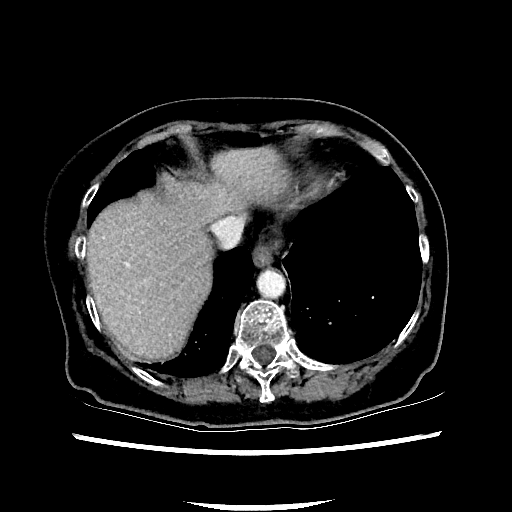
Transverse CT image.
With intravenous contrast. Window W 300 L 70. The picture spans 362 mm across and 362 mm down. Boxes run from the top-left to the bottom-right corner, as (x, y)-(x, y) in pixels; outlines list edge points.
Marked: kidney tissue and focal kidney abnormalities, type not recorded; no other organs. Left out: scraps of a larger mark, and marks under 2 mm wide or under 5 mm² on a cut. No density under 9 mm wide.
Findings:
This slice is roughly 5 cm above the level of the kidneys and shows no kidney.